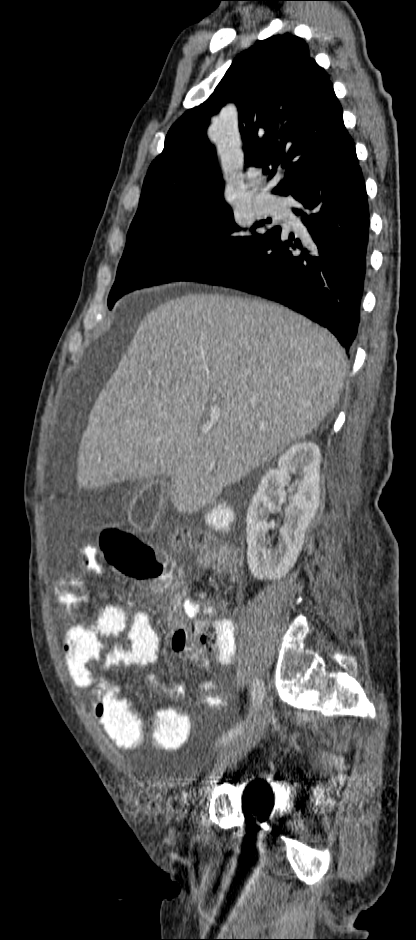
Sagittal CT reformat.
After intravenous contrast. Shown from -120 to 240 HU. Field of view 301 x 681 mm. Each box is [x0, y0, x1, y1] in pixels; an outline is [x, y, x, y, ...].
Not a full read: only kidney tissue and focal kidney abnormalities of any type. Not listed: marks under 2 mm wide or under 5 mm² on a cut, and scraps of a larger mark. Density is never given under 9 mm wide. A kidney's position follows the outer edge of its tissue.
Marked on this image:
Right kidney tissue: [245, 439, 323, 584].
No focal abnormality is marked in the right kidney on this image.